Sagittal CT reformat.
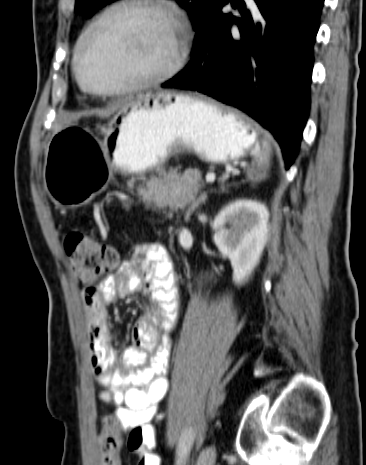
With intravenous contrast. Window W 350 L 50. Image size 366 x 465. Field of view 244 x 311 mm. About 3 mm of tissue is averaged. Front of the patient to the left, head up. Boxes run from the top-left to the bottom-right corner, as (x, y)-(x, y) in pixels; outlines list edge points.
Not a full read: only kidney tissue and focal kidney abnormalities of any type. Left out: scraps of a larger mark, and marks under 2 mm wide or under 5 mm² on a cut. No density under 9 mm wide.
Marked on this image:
Left kidney tissue: (211, 196)-(271, 286).
No focal abnormality is marked in the left kidney on this image.